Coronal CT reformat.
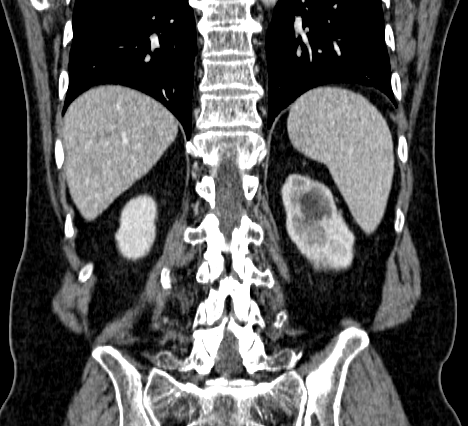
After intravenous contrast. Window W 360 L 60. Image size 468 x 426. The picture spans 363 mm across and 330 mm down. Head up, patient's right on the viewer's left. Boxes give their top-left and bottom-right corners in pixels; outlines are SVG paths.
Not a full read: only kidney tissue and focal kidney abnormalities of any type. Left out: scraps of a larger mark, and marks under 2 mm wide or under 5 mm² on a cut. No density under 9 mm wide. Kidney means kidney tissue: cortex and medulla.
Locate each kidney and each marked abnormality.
The right renal parenchyma is at x1=114 y1=197 x2=158 y2=261. Left kidney tissue: x1=279 y1=172 x2=356 y2=271.
No focal abnormality is recorded in either kidney on this cut.